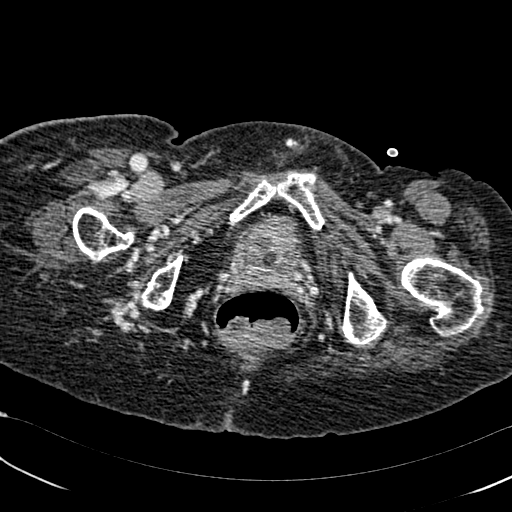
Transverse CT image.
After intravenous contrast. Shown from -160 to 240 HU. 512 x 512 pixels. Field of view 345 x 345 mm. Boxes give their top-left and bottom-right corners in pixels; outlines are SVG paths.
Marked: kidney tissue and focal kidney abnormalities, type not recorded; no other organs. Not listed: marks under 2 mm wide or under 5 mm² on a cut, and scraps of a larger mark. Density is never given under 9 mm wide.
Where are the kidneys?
This slice is about 21 cm below the level of the kidney and shows no kidney.
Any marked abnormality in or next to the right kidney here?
No.
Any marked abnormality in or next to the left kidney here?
No.